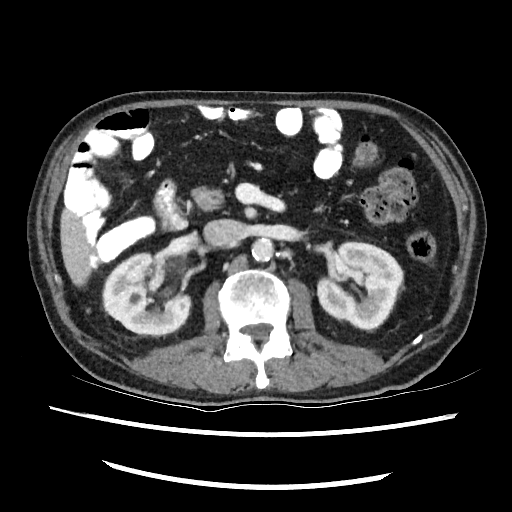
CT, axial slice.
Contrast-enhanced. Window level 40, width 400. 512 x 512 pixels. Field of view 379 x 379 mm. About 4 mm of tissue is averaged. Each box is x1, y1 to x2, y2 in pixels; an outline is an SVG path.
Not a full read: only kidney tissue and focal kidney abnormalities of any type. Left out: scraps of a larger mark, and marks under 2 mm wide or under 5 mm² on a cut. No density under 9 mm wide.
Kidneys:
Right kidney tissue: outline M143 253L150 254L151 258L153 259L149 269L147 270L145 280L140 285V286L143 289H145L144 291L146 292V310L150 312H162L165 310L166 305L176 300L178 297L189 296L190 299V311L185 323L176 331L169 332L168 334H136L135 332L128 330L125 326H123L121 322H119L114 317L109 315L104 307L105 282L107 281L108 277L111 275L113 270L120 263L126 261L132 255Z; the slice crosses its mid portion. Left kidney tissue: outline M346 242L367 243L368 245H373L378 247L379 249L386 251L396 259V261L399 263L401 267V271L403 272V281L401 282L399 289L397 290L396 300L394 301L392 309L390 310L388 316L385 318L384 322L380 326L374 328L373 330H363L362 328L355 327L353 324L347 322L346 320L336 319L322 307V305L320 304L319 297L317 296V285L319 284V281L323 277H328L332 278L347 295L353 297L356 303L360 304L365 302L367 298V291L365 288L367 275L362 270L354 269L353 267H347L342 263V260L340 259L338 254L339 247Z, at the level of its mid portion.
1.0 x 0.9 cm focal lesion of the right kidney, at x1=128 y1=292 x2=142 y2=306.
No focal lesion is recorded in the left kidney on this cut.